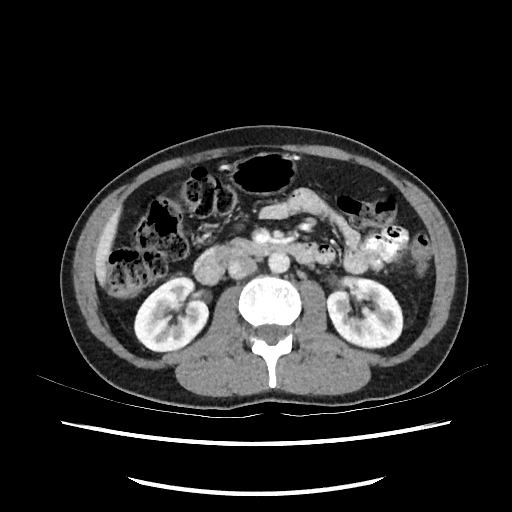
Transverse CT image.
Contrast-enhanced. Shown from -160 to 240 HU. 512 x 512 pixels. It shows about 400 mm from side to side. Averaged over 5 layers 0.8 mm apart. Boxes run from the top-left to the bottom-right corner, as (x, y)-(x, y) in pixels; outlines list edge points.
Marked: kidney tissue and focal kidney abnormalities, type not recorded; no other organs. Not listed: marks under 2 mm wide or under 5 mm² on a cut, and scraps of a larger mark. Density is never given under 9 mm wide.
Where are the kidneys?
Right kidney (133, 275)-(210, 354), cut through its mid portion. Left kidney (325, 276)-(405, 351).
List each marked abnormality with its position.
No focal lesion is recorded in either kidney on this cut.